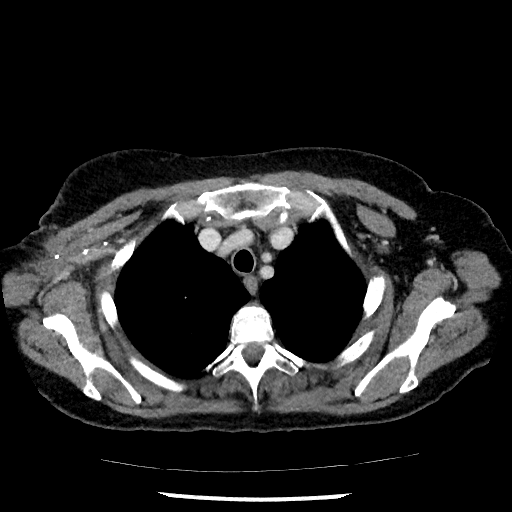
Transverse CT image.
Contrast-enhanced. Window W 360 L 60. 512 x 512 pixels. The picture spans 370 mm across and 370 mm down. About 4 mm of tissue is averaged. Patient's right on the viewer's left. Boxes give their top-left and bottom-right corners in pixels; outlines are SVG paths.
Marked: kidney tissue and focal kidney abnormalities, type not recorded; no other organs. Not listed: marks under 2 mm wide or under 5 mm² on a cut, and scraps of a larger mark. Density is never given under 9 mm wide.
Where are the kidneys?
The slice lies above the level of the kidneys, by roughly 24 cm; no kidney tissue is cut.
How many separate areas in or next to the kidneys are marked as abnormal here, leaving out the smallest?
None.